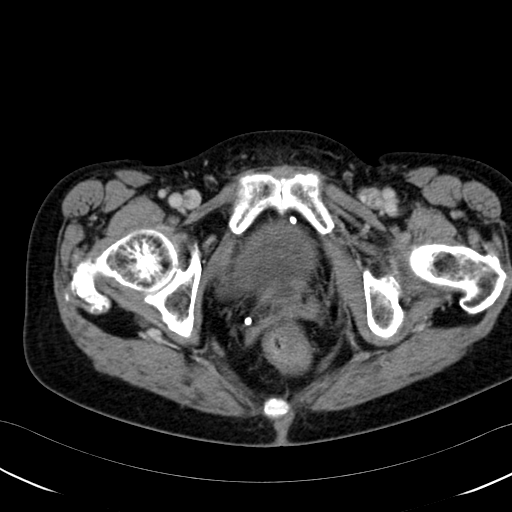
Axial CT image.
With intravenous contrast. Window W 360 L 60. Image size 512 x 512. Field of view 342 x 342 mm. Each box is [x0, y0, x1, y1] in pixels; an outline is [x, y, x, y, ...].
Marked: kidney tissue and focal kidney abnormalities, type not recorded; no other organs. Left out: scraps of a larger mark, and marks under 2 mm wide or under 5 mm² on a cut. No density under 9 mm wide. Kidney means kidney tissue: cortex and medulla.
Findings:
The slice lies below the level of the kidneys, by roughly 15 cm; no kidney tissue is cut.